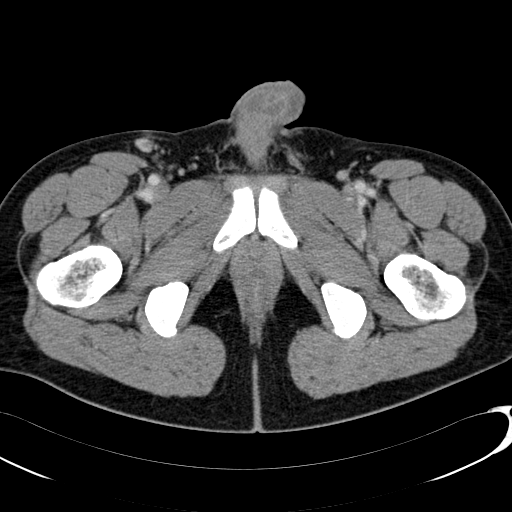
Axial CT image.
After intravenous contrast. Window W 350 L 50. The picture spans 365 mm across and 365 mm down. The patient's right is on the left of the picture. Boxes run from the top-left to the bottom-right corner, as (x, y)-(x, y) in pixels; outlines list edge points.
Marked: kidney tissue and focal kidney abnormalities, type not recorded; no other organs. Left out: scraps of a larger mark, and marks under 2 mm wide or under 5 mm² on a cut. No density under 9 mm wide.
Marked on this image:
This slice is roughly 24 cm below the level of the kidneys and shows no kidney.